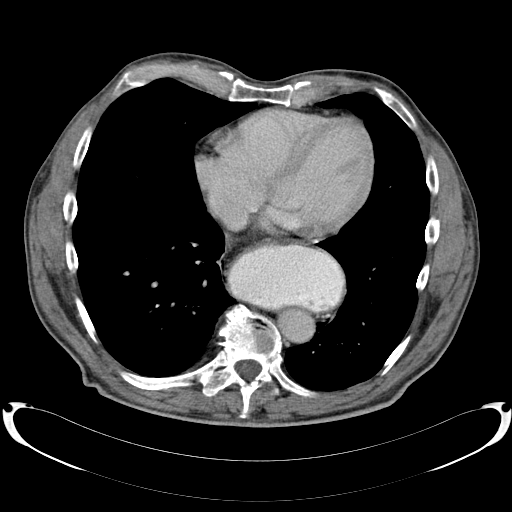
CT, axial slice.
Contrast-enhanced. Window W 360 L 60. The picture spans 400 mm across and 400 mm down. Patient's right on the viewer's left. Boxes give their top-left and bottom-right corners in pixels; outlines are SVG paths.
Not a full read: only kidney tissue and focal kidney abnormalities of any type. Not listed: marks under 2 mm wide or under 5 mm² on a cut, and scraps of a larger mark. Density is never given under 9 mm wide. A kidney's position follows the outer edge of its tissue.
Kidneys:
No kidney is on this slice, which lies about 3 cm above the level of the kidneys.